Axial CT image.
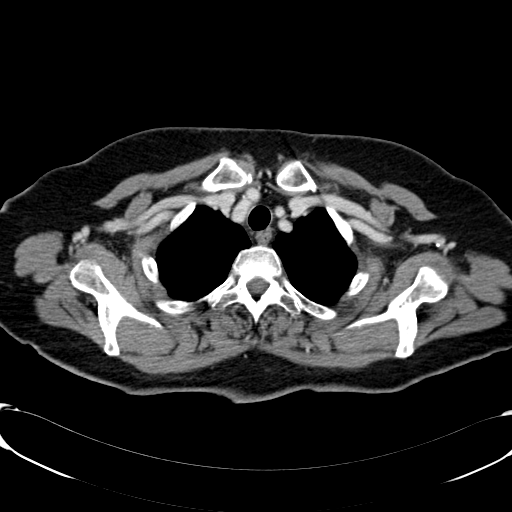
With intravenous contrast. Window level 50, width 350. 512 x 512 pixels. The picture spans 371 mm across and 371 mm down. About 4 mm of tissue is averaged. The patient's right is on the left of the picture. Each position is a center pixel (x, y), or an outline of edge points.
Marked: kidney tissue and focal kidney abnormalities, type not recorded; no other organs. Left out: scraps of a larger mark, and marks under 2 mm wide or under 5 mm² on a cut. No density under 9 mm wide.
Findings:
The slice lies above the level of the kidneys, by about 21 cm; no kidney tissue is cut.